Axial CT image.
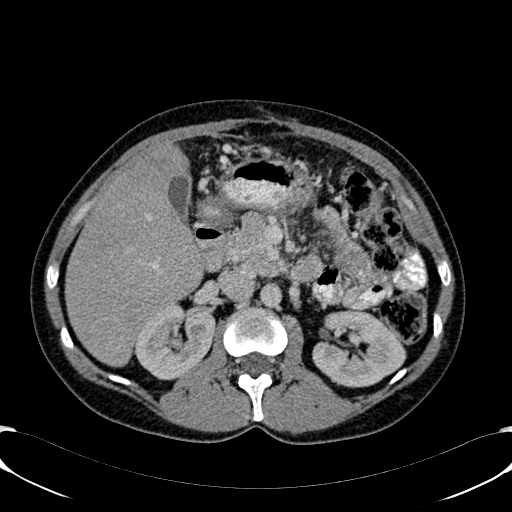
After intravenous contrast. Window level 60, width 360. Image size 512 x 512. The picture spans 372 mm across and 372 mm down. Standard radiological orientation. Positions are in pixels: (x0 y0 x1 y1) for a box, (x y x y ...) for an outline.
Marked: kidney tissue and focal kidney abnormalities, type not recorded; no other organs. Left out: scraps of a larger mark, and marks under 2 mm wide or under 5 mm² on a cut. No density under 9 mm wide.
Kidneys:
Right kidney (134 301 217 382). Left kidney (311 310 408 390).
No focal lesion is recorded in either kidney on this cut.